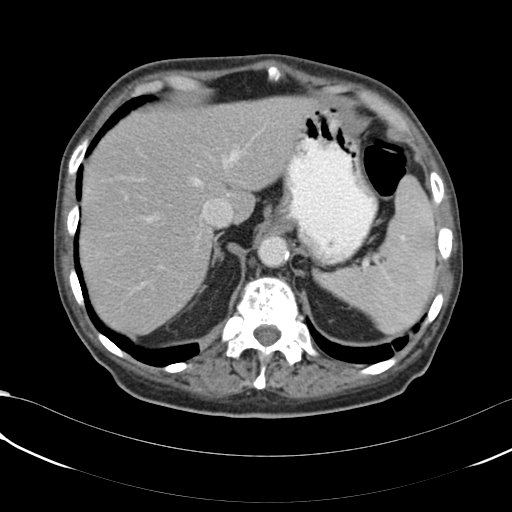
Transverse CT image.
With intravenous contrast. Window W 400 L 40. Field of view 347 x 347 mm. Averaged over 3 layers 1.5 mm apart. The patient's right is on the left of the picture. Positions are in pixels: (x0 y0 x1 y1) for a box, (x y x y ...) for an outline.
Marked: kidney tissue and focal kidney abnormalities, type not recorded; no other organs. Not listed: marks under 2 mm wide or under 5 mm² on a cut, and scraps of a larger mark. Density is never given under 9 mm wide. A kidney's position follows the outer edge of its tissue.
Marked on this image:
This slice is less than 3 cm above the level of the kidneys and shows no kidney.